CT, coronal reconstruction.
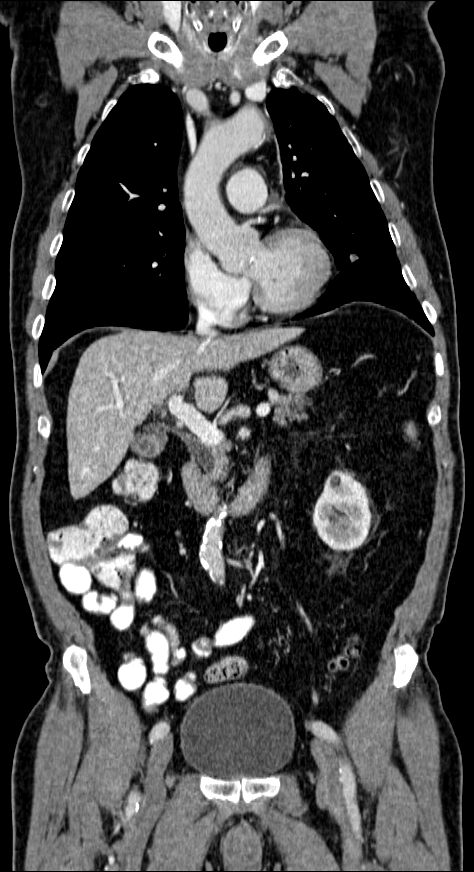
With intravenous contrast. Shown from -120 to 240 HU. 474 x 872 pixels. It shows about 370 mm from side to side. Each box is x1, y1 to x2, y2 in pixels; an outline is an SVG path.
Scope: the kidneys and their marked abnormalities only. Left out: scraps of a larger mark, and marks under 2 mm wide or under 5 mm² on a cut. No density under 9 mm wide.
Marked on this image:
No right kidney on this image. The left renal parenchyma is at x1=312 y1=470 x2=373 y2=555.
The left kidney has an abnormality of 8 x 7 mm, at x1=329 y1=475 x2=341 y2=487.